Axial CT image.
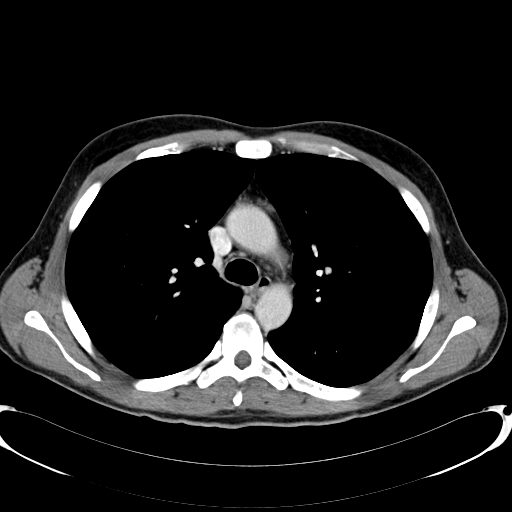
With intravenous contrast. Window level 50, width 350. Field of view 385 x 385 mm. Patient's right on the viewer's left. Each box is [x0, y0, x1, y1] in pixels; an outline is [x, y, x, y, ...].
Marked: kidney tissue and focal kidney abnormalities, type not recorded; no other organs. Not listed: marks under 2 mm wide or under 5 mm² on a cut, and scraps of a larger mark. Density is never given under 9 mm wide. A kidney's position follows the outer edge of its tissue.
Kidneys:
The slice lies above the level of the kidneys, by about 21 cm; no kidney tissue is cut.